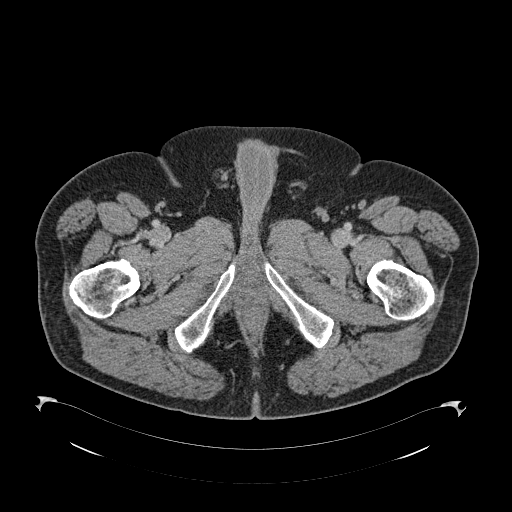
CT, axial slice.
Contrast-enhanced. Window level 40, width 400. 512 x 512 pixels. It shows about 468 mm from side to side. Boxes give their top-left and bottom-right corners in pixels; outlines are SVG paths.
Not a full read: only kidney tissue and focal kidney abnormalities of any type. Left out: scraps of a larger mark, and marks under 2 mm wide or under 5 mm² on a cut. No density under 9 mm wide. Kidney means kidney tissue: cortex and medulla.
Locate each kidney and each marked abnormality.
No kidney is on this slice, which lies about 27 cm below the level of the kidneys.